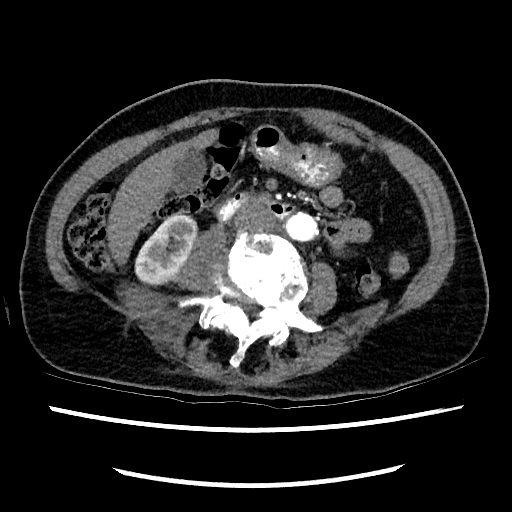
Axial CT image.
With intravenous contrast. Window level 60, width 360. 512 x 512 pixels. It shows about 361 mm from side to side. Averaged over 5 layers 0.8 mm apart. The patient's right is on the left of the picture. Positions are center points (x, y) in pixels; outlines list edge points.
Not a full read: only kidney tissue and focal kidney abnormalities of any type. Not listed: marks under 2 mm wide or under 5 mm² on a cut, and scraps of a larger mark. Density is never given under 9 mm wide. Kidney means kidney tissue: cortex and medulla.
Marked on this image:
Right kidney tissue: outline (174, 216) (189, 216) (197, 226) (197, 232) (186, 261) (173, 277) (162, 282) (153, 283) (140, 279) (135, 270) (136, 259) (139, 255) (139, 252) (157, 229) (168, 218), cut through its lower third. No left kidney on this image.
No focal abnormality is marked in the right kidney on this image.